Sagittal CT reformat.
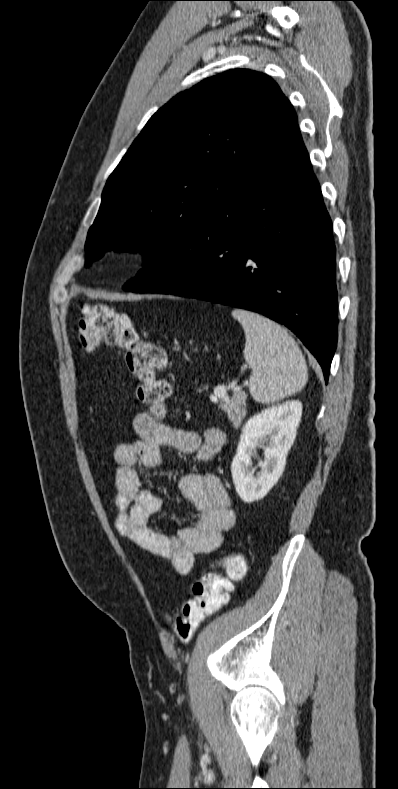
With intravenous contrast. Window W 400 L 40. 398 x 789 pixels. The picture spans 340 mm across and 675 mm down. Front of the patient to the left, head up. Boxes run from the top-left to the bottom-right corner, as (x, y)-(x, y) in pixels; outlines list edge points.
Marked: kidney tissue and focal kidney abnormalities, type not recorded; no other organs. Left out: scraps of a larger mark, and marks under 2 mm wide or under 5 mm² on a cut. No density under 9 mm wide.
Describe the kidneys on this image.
Left kidney tissue: outline (290, 402) (298, 402) (301, 405) (302, 416) (301, 421) (295, 432) (293, 445) (286, 453) (283, 472) (278, 482) (267, 491) (260, 500) (256, 500) (252, 503) (248, 503) (241, 499) (232, 479) (233, 459) (237, 453) (240, 432) (249, 421) (249, 419) (259, 410) (272, 410) (277, 405) (286, 405).
Left renal focal abnormality, at (268, 469)-(273, 474); only its edge is cut here.